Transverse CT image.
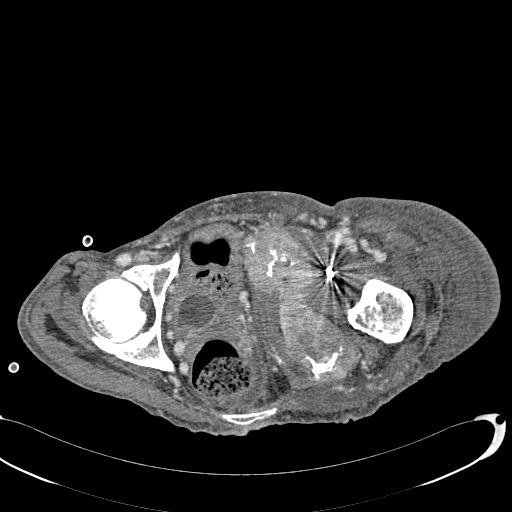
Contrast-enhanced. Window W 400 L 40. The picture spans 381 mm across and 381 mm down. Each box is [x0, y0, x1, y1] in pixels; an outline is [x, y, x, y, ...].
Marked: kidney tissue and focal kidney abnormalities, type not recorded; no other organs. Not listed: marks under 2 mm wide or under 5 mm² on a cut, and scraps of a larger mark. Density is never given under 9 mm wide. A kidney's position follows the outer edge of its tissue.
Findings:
No kidney is on this slice, which lies roughly 12 cm below the level of the kidney.